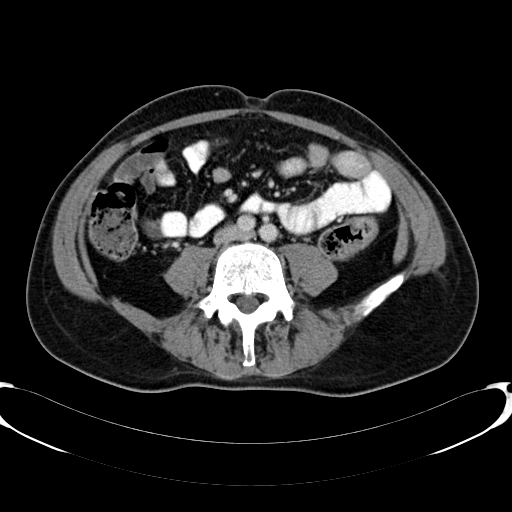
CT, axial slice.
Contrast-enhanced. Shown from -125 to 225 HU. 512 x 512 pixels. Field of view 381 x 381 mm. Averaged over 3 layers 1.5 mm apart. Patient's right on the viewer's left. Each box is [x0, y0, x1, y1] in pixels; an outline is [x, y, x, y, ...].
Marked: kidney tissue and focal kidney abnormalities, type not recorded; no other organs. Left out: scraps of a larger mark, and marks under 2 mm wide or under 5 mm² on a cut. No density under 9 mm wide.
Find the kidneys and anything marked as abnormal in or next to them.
The slice lies below the level of the kidneys, by about 3 cm; no kidney tissue is cut.